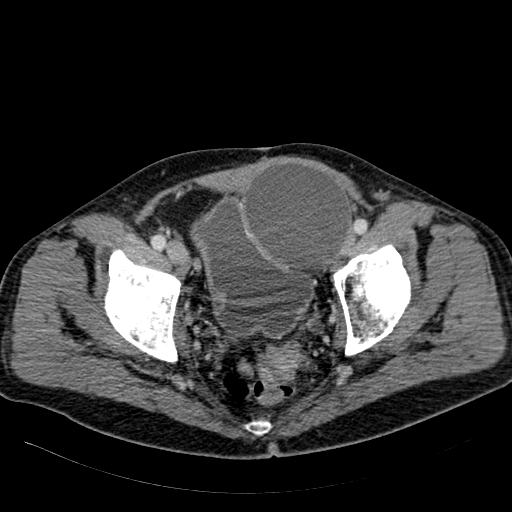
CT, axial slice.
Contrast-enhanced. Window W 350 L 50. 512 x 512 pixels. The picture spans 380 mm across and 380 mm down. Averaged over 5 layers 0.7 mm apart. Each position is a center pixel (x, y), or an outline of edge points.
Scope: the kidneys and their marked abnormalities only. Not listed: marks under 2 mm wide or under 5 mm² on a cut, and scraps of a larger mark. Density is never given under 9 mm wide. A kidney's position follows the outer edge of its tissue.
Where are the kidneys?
The slice lies below the level of the kidneys, by about 14 cm; no kidney tissue is cut.
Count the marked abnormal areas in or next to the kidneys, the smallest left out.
None.